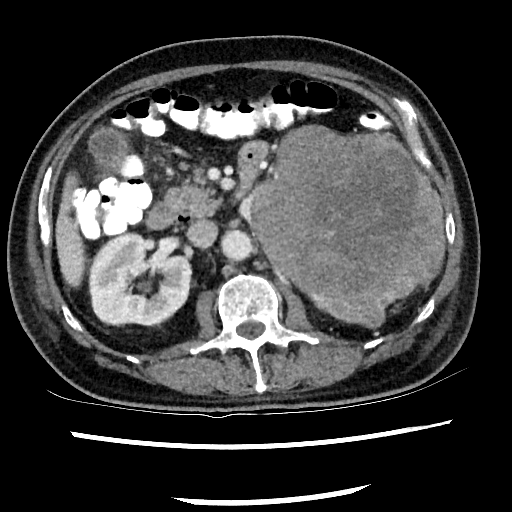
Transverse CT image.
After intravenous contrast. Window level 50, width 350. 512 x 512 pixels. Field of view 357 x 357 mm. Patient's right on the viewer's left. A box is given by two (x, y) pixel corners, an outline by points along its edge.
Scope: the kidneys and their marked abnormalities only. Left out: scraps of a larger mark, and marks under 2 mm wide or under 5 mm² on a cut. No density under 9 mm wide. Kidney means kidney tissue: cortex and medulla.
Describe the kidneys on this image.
Right kidney tissue: (88, 232)-(194, 328). No left kidney tissue is outlined on this cut, only the abnormality.
The left kidney has an abnormality of 149 mm, outline (305, 126) (324, 127) (331, 130) (337, 136) (354, 136) (362, 134) (392, 135) (387, 138) (400, 144) (409, 152) (421, 177) (435, 194) (437, 192) (438, 197) (440, 197) (442, 205) (443, 236) (445, 238) (445, 254) (442, 260) (442, 268) (439, 268) (438, 274) (436, 275) (435, 272) (427, 283) (421, 284) (411, 293) (404, 296) (404, 298) (396, 298) (391, 301) (385, 307) (384, 321) (382, 325) (378, 328) (370, 329) (373, 328) (366, 327) (368, 326) (364, 324) (348, 323) (329, 313) (322, 307) (314, 304) (308, 297) (302, 294) (294, 287) (281, 273) (277, 263) (257, 233) (253, 218) (253, 201) (255, 195) (262, 186) (268, 171) (277, 159) (280, 142) (291, 132) (301, 128) (306, 128) (307, 128); average density 50 HU.
No abnormality is recorded in the right kidney on this cut.